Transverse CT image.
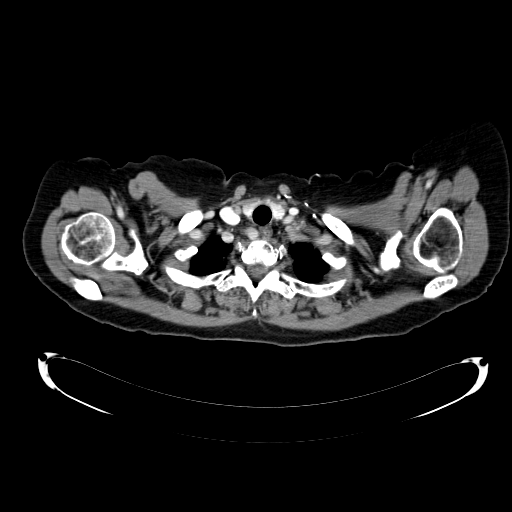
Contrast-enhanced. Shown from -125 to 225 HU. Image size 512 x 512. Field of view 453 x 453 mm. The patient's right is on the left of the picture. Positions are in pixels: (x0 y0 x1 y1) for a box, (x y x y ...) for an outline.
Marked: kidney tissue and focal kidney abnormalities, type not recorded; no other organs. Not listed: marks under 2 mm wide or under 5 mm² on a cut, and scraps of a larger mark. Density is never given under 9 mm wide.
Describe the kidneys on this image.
The slice lies above the level of the kidneys, by about 26 cm; no kidney tissue is cut.